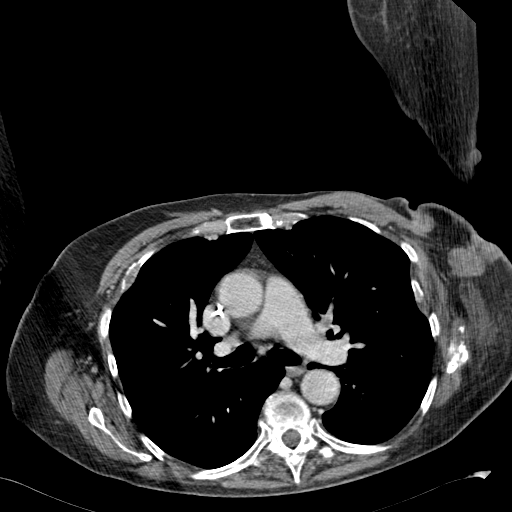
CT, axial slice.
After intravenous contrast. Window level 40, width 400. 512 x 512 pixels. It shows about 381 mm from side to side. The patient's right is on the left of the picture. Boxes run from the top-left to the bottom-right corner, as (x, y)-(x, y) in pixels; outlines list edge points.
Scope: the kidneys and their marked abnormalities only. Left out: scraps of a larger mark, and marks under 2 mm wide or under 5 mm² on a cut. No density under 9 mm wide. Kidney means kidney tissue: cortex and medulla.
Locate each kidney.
This slice is roughly 12 cm above the level of the kidneys and shows no kidney.
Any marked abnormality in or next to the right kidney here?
No.
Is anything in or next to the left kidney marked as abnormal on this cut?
No.